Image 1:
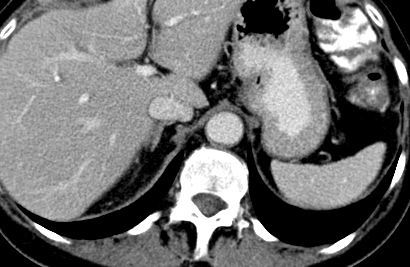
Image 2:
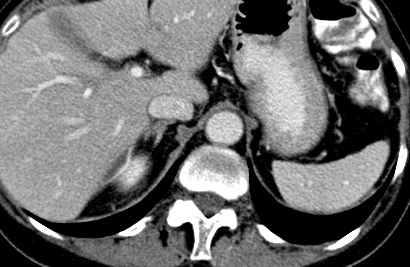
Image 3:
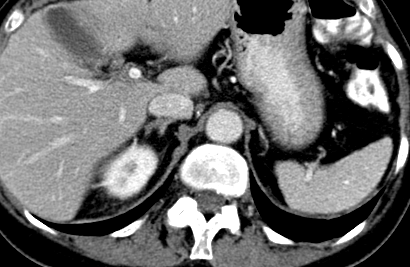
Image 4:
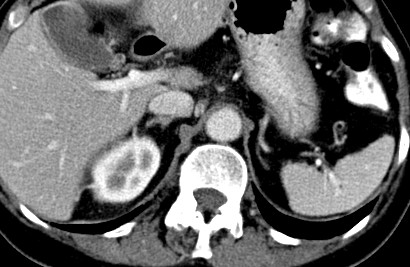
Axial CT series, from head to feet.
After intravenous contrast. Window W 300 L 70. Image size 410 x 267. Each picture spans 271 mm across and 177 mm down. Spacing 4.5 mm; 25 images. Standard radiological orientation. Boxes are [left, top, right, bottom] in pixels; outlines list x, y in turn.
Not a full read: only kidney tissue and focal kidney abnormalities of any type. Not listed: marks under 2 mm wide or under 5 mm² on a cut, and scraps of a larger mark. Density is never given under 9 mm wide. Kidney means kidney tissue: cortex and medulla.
The right kidney comes into view on image 2. On image 2, right kidney [117, 154, 149, 191].
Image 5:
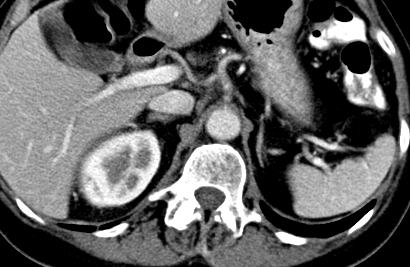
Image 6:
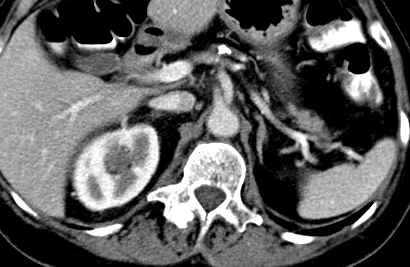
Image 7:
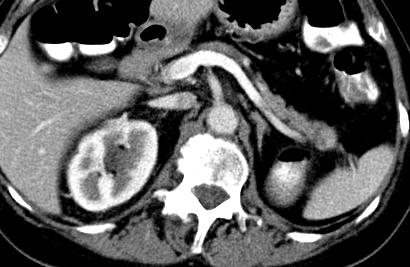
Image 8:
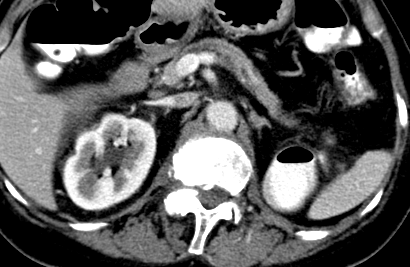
On image 7, right kidney [64, 117, 159, 213]. The right kidney has a focal abnormality of 1.0 x 0.7 cm, lateral upper third, seen on image 5, [86, 175, 92, 182].
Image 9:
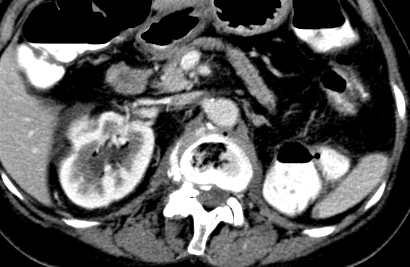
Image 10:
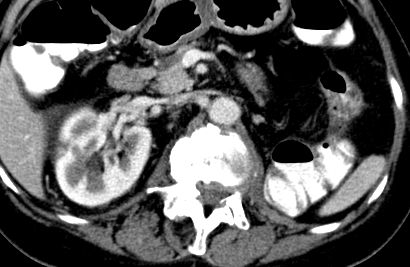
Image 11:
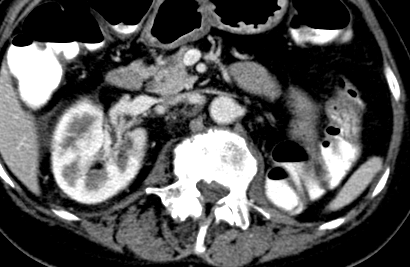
Image 9: right kidney [57, 111, 156, 210].
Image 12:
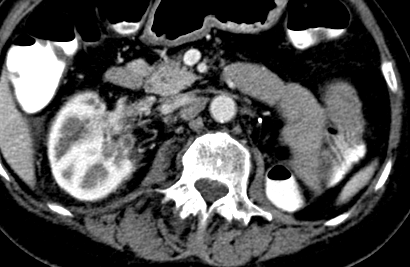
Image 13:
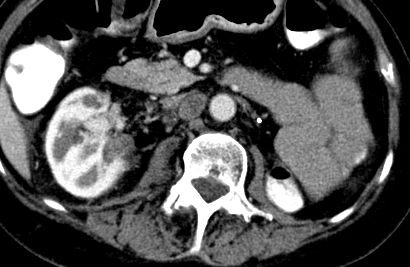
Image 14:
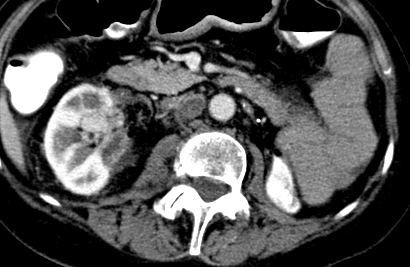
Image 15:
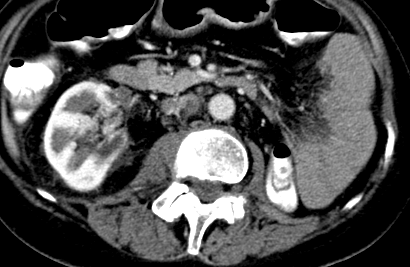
On image 14, right kidney [42, 83, 137, 196]. Focal abnormality of the right kidney, medial middle third, 0.7 x 0.6 cm, seen on image 12, [122, 135, 133, 147]. 1.0 x 0.5 cm focal abnormality of the right kidney, medial middle third, seen from image 13 to 14; on image 14 it is at [123, 138, 133, 147].
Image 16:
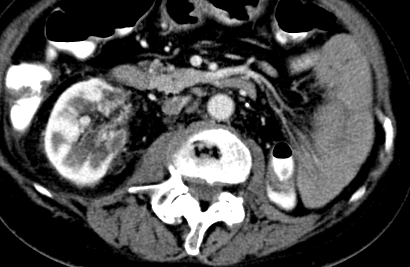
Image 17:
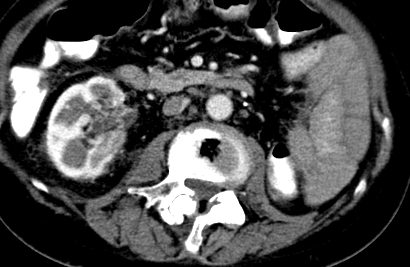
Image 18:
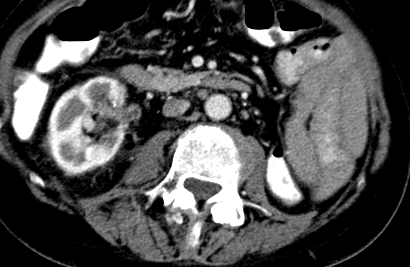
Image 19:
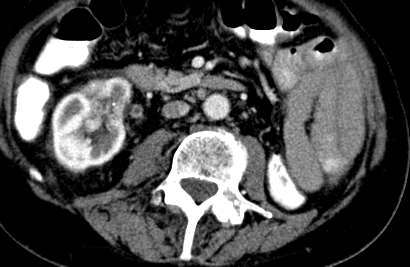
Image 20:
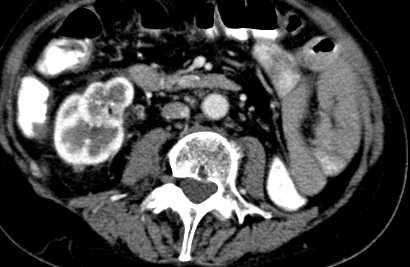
Image 16: right kidney [43, 77, 129, 187]. Images 16 to 20: no focal abnormality recorded.
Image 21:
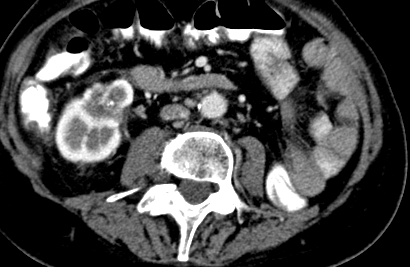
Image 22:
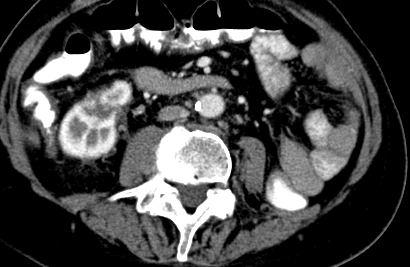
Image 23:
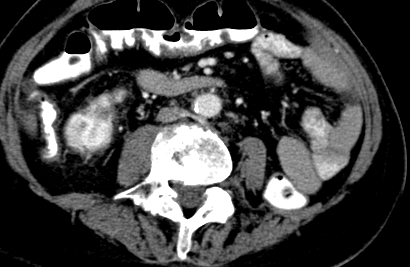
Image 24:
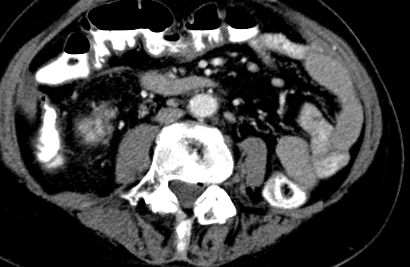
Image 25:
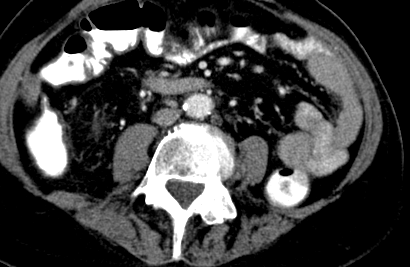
On image 24, right kidney [75, 106, 116, 146]. No focal abnormality is marked on images 21 to 25. The right kidney ends on image 24.
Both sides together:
The right kidney measures about 11.5 cm from pole to pole (tissue volume about 210 mL), with three marked focal abnormalities.
There is no left kidney.